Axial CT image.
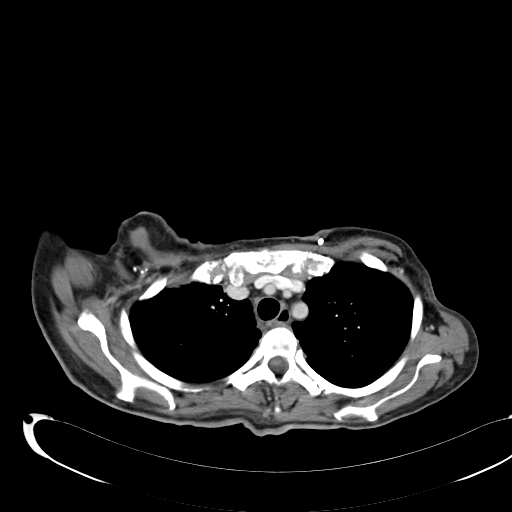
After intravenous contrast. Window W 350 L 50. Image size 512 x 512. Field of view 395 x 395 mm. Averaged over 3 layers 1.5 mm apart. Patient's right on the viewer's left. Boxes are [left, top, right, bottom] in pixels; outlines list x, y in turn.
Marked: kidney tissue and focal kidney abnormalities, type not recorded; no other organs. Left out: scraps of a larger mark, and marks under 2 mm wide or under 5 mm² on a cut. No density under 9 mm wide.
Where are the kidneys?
The slice lies above the level of the kidneys, by roughly 17 cm; no kidney tissue is cut.
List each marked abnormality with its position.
None.